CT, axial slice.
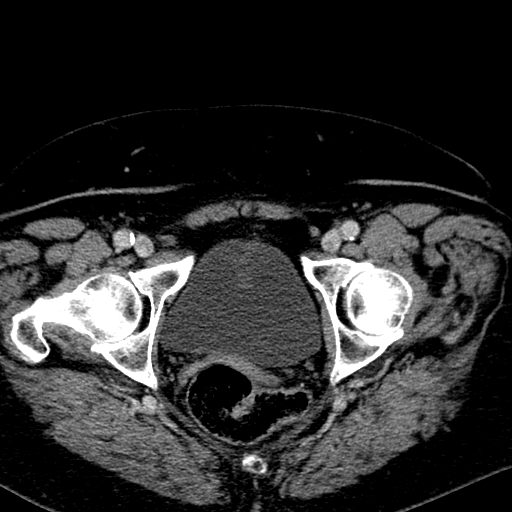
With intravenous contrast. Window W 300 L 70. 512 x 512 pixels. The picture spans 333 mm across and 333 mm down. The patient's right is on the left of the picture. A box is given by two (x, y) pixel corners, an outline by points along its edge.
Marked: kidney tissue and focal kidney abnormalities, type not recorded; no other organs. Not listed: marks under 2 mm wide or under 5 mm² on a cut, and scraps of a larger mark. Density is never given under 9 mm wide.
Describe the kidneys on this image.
No kidney is on this slice, which lies roughly 16 cm below the level of the kidneys.